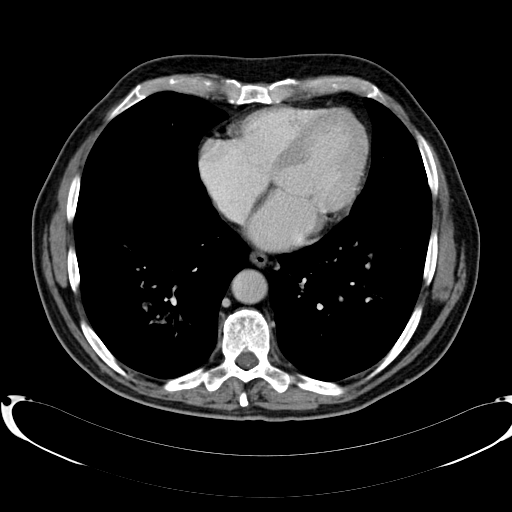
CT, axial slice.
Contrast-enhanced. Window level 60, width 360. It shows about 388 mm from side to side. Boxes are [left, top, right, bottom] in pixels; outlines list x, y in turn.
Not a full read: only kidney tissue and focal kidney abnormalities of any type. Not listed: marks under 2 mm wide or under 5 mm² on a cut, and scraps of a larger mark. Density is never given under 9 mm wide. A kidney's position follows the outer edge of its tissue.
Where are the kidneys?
The slice lies above the level of the kidneys, by roughly 11 cm; no kidney tissue is cut.
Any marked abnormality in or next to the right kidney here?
No.
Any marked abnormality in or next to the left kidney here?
No.